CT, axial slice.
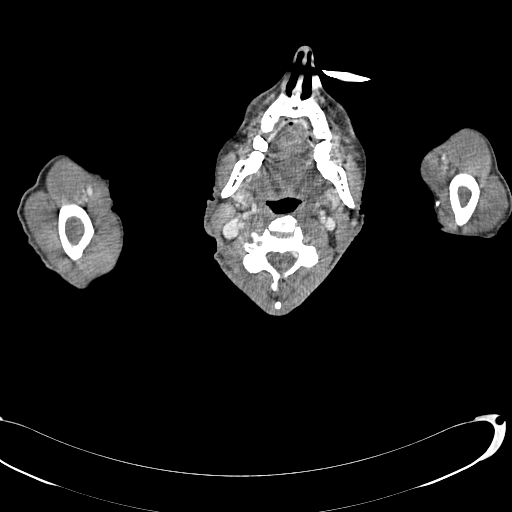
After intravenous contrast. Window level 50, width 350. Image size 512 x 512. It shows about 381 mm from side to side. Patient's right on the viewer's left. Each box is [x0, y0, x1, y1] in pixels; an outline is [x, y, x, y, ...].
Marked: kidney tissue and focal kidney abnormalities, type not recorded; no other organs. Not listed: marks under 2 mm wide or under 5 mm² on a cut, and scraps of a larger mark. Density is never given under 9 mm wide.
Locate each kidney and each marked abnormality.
The slice lies above the level of the kidney, by roughly 39 cm; no kidney tissue is cut.